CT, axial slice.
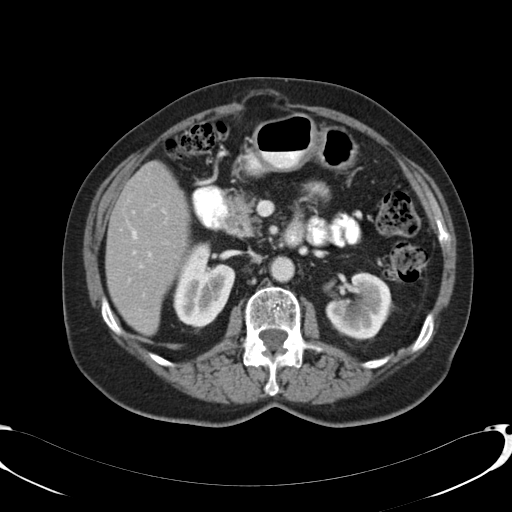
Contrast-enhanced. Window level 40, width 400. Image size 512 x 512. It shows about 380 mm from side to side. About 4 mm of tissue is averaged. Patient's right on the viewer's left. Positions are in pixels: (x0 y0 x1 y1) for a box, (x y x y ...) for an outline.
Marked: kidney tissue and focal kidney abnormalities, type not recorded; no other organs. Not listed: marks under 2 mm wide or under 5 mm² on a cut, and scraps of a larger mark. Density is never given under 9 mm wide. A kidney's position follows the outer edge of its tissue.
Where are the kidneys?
Right kidney tissue: outline (198 246 206 247 209 252 209 257 206 263 207 270 212 270 219 265 225 265 231 267 230 268 235 273 232 289 230 291 224 308 217 318 205 327 193 327 192 325 187 325 184 323 185 322 179 317 175 307 175 294 184 266 191 252), cut through its upper pole. Left kidney tissue: outline (358 272 370 273 376 276 377 278 383 280 387 284 389 288 389 293 391 294 391 309 389 310 387 319 385 320 383 326 380 328 379 333 375 337 367 338 366 340 357 340 356 338 342 334 340 331 335 329 326 314 326 307 330 302 333 302 334 300 350 300 351 303 347 307 345 312 349 316 358 316 360 314 362 306 358 302 361 300 361 297 354 292 354 288 356 287 353 286 352 283 352 276 357 274), cut through its mid portion.
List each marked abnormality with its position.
Focal lesion of the left kidney, 13 by 11 mm, at (344 301 363 317); mean about 15 HU, near water density, darker than the nearby kidney tissue (about 75 HU).
The right kidney shows no marked focal lesion here.